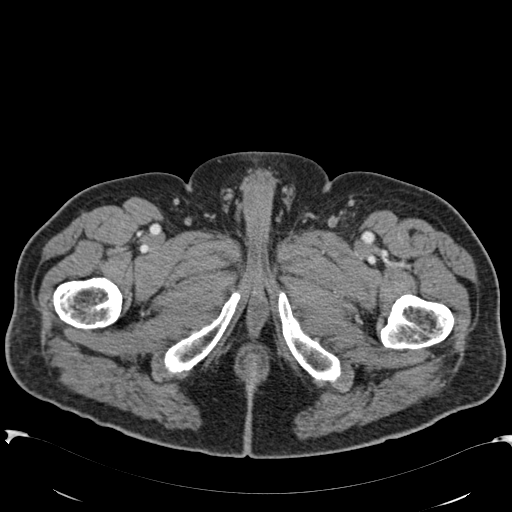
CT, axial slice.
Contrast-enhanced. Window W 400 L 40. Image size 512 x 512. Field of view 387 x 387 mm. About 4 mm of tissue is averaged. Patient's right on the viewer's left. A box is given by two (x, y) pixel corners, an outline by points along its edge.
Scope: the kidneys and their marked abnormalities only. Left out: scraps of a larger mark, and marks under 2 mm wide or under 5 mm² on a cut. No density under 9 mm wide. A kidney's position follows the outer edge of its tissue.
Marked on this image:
This slice is about 24 cm below the level of the kidneys and shows no kidney.